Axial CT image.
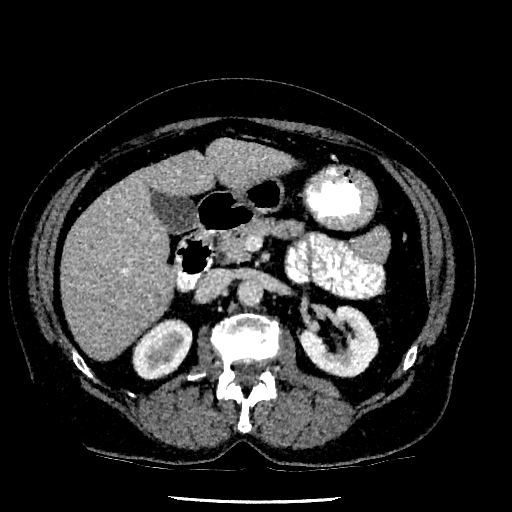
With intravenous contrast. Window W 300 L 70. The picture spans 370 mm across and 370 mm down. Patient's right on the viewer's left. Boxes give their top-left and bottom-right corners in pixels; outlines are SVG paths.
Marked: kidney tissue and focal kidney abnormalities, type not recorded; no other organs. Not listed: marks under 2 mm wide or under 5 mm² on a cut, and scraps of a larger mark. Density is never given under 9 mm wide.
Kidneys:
The right renal parenchyma is at x1=132 y1=319 x2=195 y2=381, at the level of its upper pole. Left kidney x1=299 y1=305 x2=380 y2=379; the slice crosses its interpolar region.
No focal abnormality is marked in either kidney on this image.